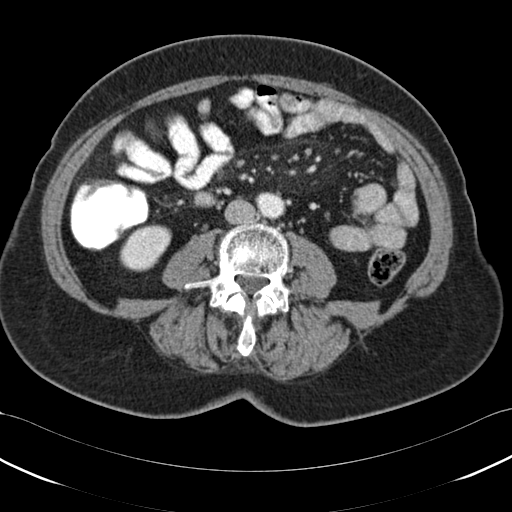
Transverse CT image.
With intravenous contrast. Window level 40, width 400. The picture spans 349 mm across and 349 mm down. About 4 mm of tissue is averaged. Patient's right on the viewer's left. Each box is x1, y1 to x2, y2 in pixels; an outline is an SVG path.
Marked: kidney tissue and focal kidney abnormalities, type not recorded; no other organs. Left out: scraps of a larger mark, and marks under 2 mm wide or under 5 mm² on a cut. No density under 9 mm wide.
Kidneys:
Right kidney tissue: outline M150 224H163L164 226L169 227L170 232L172 233L170 244L167 247L166 251L161 255L160 260L158 261L156 266L147 271L131 270L130 268L126 267L120 260V251L122 250V246L125 243L126 239L135 230L140 229L141 227L149 226Z; the slice crosses its lower third. No left kidney on this image.
The right kidney shows no marked focal lesion here.